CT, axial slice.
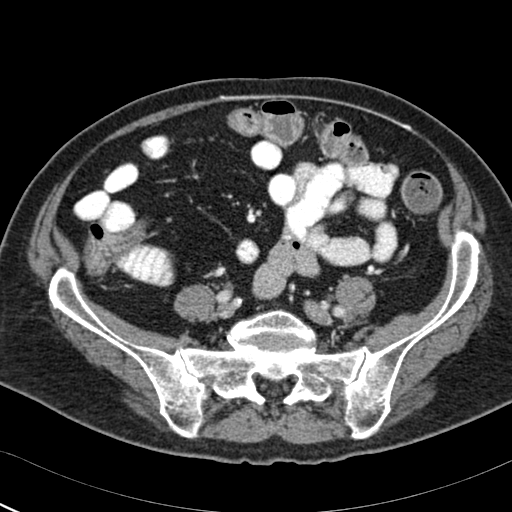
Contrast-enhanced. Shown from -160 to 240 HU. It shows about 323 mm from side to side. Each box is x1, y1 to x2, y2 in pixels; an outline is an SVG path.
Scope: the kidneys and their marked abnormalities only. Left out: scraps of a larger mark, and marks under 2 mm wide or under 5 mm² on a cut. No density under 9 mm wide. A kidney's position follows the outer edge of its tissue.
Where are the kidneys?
The slice lies below the level of the kidneys, by about 6 cm; no kidney tissue is cut.
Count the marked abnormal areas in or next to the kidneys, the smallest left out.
None.